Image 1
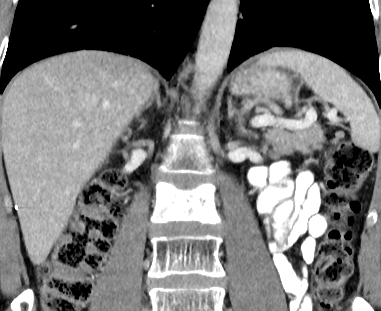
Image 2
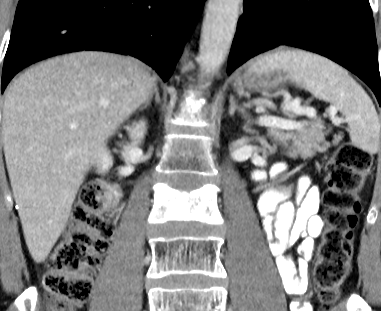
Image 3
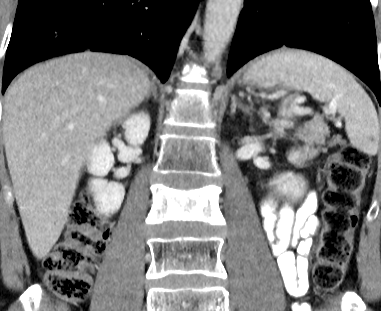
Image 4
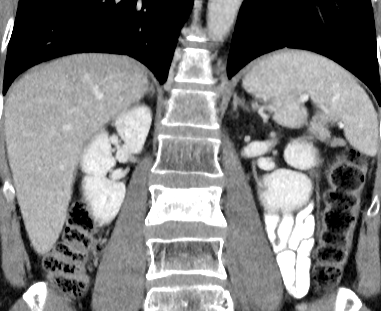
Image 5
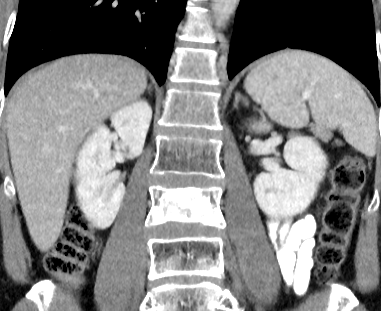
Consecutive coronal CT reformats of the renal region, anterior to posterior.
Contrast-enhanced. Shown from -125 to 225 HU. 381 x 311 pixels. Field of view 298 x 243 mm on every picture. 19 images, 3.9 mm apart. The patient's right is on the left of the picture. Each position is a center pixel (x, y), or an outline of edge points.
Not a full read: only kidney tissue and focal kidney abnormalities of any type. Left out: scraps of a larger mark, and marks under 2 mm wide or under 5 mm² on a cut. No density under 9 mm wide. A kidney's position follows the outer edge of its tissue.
Right kidney: first seen on image 2. The left kidney comes into view on image 3. No lesion is marked on images 1 to 5.
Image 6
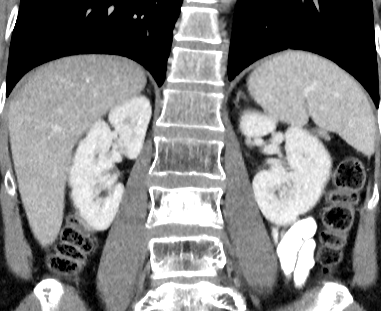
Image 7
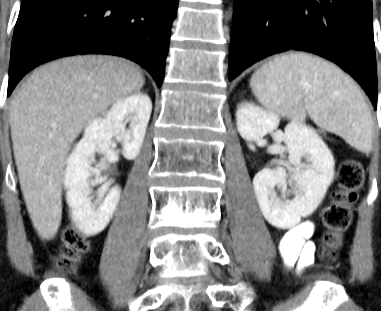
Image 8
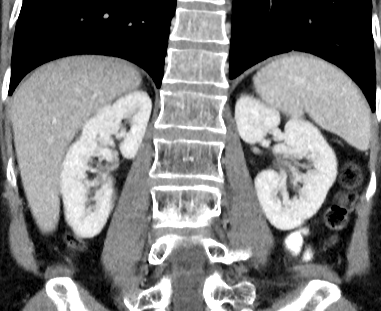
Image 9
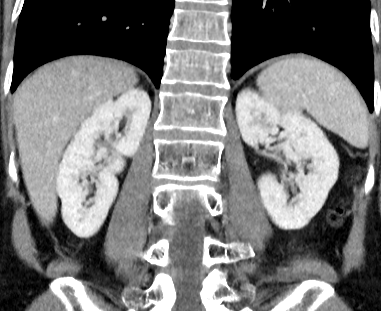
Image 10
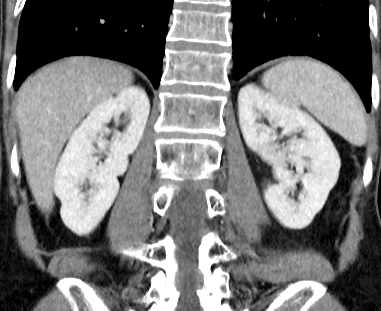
On image 9, right kidney center (104, 164) and left kidney center (287, 160). No lesion is marked on images 6 to 10.
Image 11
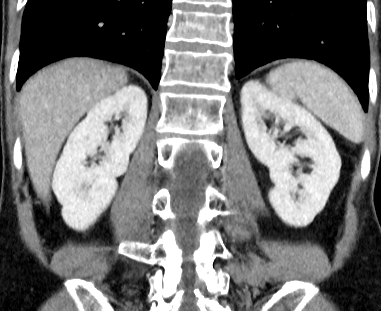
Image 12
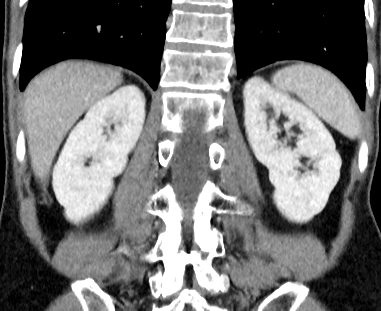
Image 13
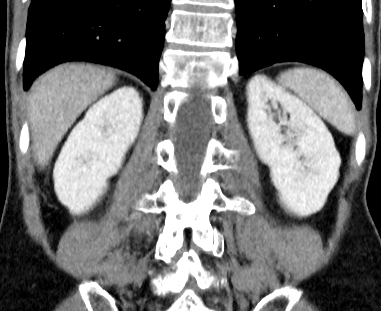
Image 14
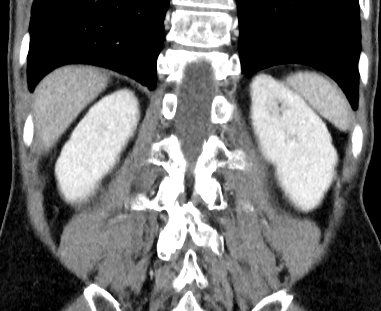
On image 14, right kidney center (97, 146) and left kidney center (294, 141). No lesion is marked on images 11 to 14.
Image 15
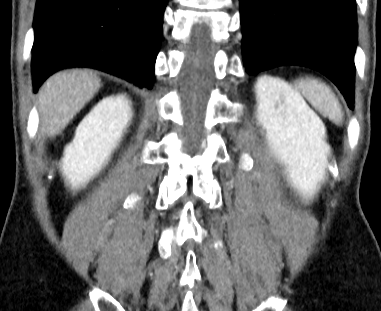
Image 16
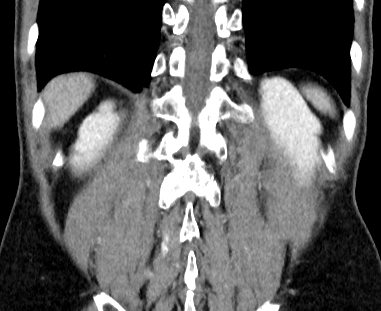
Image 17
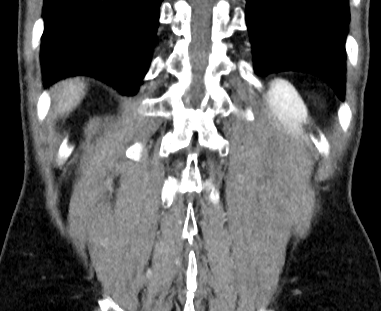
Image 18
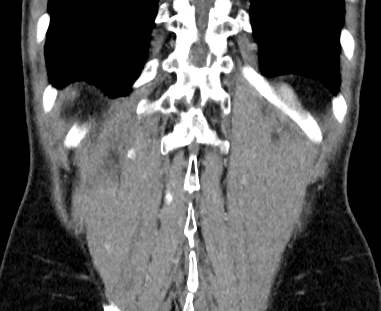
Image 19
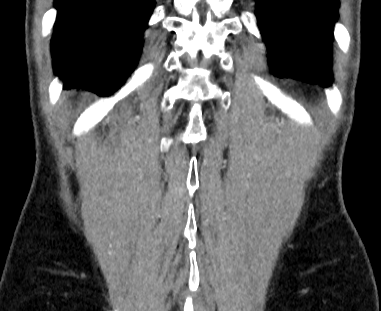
No lesion is marked on images 15 to 19. The right kidney ends on image 17. The left kidney ends on image 18.
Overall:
The right kidney measures about 12.5 cm from pole to pole (tissue volume about 170 mL), with no marked lesions.
Left kidney: about 12.5 cm long, about 180 mL of kidney tissue, no marked lesions.